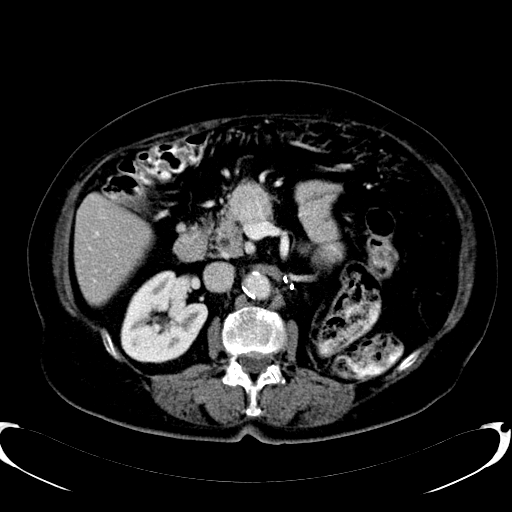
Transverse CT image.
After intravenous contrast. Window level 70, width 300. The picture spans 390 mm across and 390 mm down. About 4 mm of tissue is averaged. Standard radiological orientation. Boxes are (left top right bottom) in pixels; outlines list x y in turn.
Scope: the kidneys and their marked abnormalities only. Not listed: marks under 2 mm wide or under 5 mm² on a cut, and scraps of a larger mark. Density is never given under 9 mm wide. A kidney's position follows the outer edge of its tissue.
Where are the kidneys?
Right kidney tissue: outline (164 272 172 272 175 274 175 290 169 300 168 310 155 312 152 315 151 319 148 321 148 325 154 326 155 324 160 328 160 333 167 332 171 327 171 322 175 314 184 306 193 305 194 303 202 303 204 306 206 306 208 316 206 322 202 325 201 330 198 332 196 339 193 341 190 347 180 356 172 358 171 360 160 362 135 360 126 353 122 345 123 322 125 321 127 310 129 309 130 303 133 300 134 295 144 284 146 284 148 281 157 276 158 274), cut through its mid portion. The left kidney is absent.
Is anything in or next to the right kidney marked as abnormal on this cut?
No. No lesion is recorded in the right kidney on this cut.
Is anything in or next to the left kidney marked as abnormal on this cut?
No.